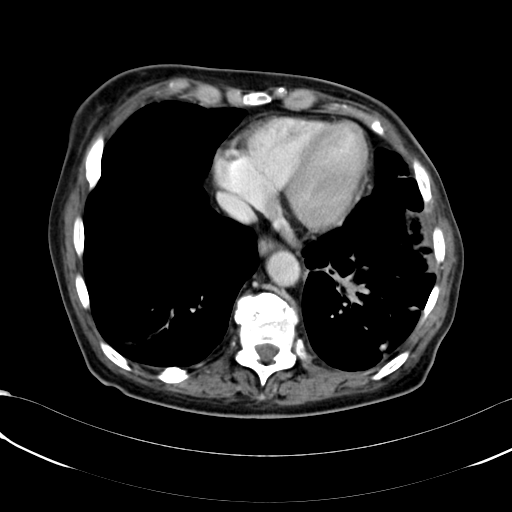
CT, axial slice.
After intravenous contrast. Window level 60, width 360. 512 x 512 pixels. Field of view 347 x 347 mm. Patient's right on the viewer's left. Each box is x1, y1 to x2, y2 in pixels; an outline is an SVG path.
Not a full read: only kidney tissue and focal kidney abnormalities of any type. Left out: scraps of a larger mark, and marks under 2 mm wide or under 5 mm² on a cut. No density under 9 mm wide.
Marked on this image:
No kidney is on this slice, which lies about 4 cm above the level of the kidneys.